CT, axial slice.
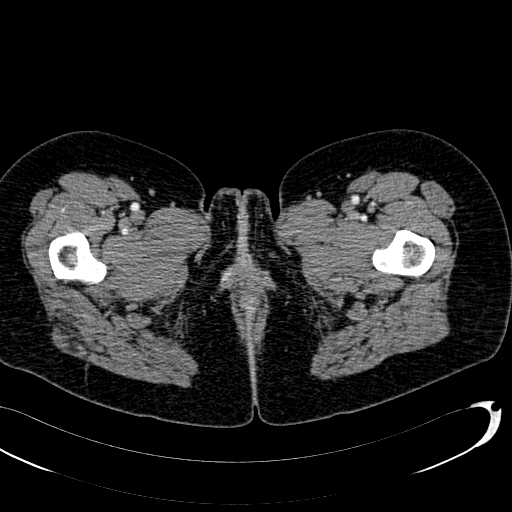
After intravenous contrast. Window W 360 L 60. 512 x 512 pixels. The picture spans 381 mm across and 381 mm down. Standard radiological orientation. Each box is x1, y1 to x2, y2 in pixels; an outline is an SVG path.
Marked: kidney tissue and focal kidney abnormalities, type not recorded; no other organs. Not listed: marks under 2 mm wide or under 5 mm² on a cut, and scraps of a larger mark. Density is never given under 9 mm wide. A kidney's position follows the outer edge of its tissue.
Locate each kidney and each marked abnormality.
No kidney is on this slice, which lies roughly 22 cm below the level of the kidneys.